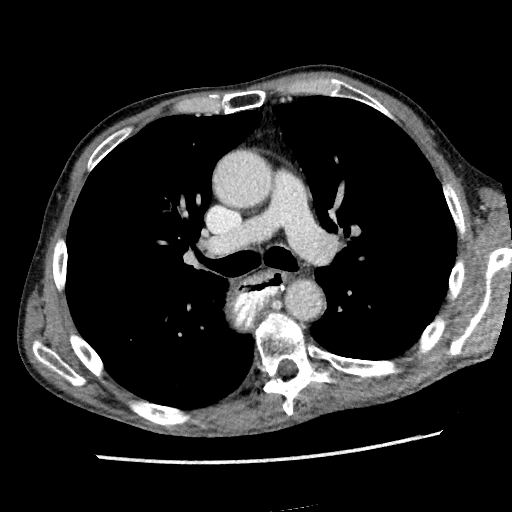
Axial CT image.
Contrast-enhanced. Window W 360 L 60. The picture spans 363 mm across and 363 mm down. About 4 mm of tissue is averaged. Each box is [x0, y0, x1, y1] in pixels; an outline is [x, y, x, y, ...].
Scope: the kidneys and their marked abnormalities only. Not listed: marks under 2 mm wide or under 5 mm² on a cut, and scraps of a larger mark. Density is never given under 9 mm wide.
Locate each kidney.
This slice is about 12 cm above the level of the kidneys and shows no kidney.
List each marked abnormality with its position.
None.